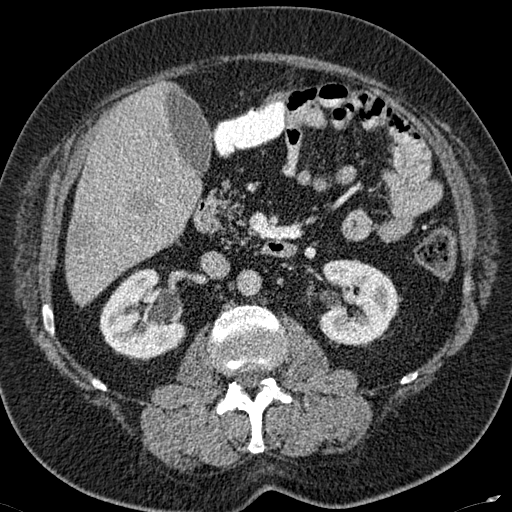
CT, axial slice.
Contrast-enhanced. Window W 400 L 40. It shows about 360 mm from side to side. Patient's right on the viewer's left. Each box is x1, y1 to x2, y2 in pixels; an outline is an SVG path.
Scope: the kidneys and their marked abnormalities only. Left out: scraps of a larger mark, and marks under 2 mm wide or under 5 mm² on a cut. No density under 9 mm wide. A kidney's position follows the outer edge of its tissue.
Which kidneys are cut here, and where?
Right kidney tissue: x1=99 y1=268 x2=187 y2=362, at the level of its mid portion. Left kidney x1=319 y1=258 x2=400 y2=346, at the level of its mid portion.
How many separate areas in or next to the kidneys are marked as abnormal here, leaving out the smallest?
None.
No focal abnormality is marked in either kidney on this image.